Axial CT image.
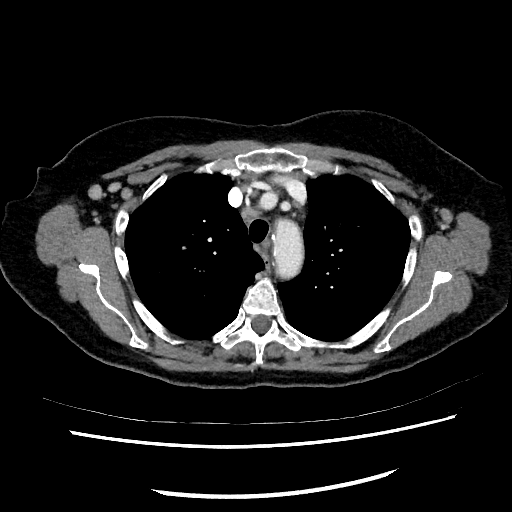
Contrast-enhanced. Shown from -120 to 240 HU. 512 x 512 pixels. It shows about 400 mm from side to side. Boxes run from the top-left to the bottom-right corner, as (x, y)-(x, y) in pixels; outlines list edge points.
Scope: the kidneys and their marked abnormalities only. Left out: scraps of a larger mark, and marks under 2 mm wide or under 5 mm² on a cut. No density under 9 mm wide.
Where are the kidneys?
This slice is about 18 cm above the level of the kidneys and shows no kidney.
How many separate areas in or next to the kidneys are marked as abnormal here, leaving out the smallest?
None.